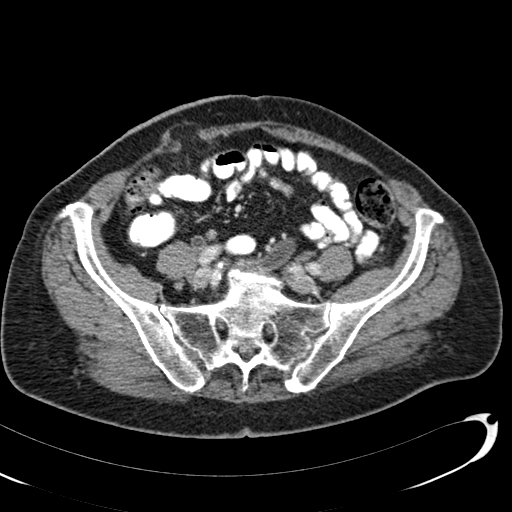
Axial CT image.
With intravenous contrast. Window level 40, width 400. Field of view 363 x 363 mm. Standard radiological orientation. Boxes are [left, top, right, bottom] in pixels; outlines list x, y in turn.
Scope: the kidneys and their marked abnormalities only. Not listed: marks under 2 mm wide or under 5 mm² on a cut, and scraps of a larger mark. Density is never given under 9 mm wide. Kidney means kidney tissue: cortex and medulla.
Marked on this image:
No kidney is on this slice, which lies about 5 cm below the level of the kidneys.